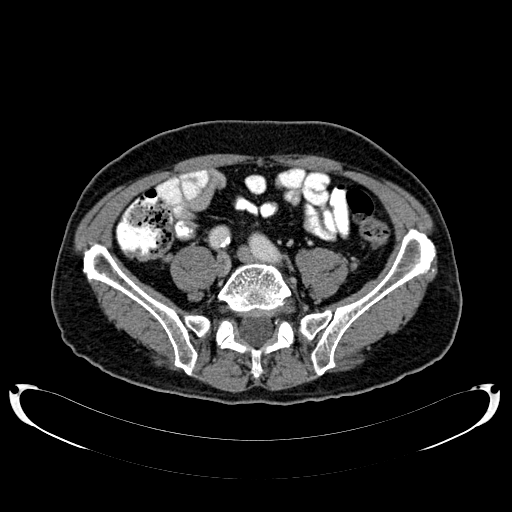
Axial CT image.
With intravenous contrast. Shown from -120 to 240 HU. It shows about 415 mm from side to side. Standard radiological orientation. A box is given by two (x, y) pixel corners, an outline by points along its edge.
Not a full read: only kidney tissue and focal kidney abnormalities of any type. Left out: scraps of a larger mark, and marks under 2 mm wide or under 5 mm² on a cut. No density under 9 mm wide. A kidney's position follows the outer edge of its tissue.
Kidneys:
This slice is about 6 cm below the level of the kidneys and shows no kidney.